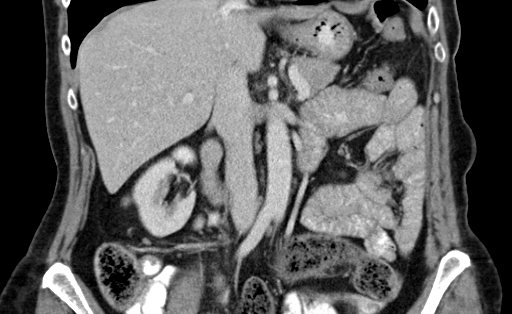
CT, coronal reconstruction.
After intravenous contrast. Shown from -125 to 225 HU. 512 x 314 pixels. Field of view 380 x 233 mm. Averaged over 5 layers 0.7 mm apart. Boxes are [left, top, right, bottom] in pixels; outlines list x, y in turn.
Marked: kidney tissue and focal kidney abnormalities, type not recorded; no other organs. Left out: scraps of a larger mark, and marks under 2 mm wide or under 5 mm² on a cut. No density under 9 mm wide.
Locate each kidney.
Right kidney tissue: [132, 157, 197, 240]. The left kidney is not seen on this cut.
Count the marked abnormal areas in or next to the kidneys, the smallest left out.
None.
No focal lesion is recorded in the right kidney on this cut.